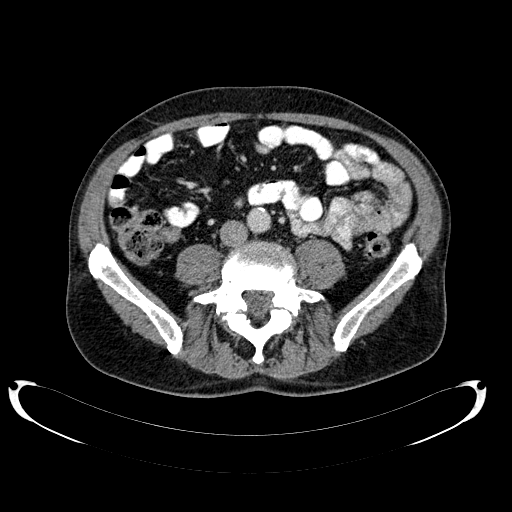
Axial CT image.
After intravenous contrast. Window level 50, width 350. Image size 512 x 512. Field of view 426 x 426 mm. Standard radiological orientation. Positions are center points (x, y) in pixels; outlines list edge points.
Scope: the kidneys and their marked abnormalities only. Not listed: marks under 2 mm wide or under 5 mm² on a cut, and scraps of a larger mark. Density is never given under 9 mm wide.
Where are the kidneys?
The slice lies below the level of the kidneys, by less than 3 cm; no kidney tissue is cut.
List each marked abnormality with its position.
None.